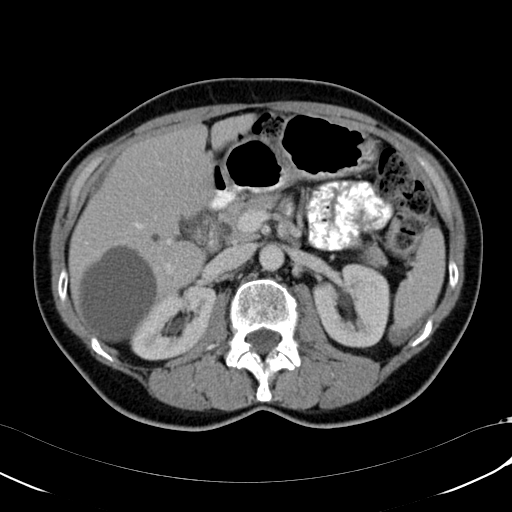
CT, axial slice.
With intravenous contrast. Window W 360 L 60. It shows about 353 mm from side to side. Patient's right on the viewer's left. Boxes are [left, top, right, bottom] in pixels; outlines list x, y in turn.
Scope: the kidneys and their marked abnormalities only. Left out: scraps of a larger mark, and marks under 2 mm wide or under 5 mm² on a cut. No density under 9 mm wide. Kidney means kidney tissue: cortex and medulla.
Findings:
The right renal parenchyma is at [131, 285, 217, 362]. Left kidney tissue: [311, 263, 391, 349], cut through its interpolar region.
No focal abnormality is recorded in either kidney on this cut.